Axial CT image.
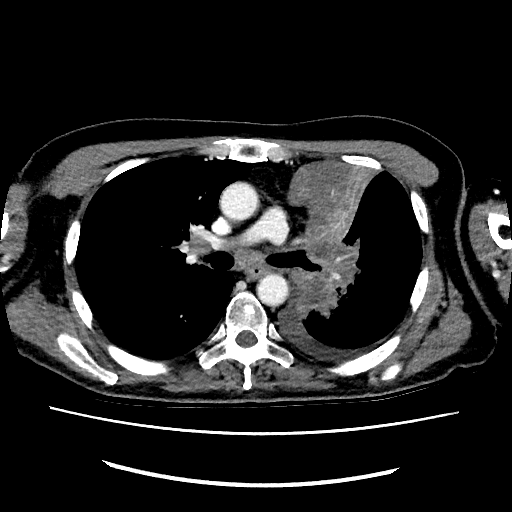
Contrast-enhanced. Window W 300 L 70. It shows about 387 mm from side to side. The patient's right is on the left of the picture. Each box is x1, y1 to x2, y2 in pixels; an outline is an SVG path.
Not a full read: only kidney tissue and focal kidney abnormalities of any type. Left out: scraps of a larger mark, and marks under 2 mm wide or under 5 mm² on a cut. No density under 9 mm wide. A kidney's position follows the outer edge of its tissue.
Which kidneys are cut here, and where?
The slice lies above the level of the kidney, by roughly 17 cm; no kidney tissue is cut.
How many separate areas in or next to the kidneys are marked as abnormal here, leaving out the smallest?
None.